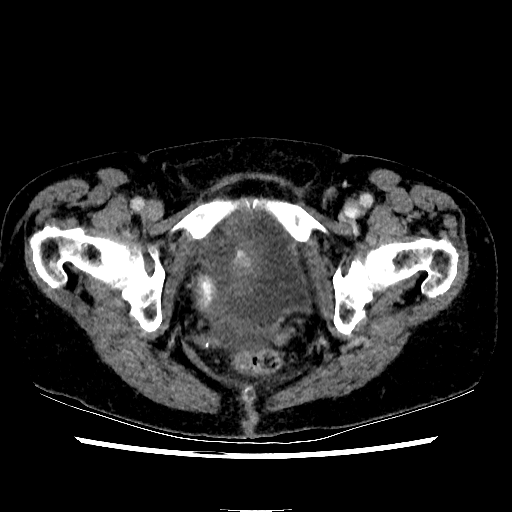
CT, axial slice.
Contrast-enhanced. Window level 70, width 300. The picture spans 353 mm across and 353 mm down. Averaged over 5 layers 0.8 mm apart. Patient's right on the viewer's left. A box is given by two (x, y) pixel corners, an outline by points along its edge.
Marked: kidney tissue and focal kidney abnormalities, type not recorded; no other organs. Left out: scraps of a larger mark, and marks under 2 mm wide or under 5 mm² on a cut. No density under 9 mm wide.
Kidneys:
The slice lies below the level of the kidneys, by roughly 17 cm; no kidney tissue is cut.